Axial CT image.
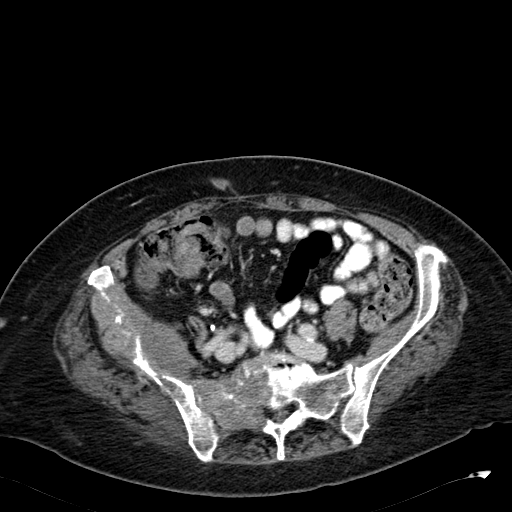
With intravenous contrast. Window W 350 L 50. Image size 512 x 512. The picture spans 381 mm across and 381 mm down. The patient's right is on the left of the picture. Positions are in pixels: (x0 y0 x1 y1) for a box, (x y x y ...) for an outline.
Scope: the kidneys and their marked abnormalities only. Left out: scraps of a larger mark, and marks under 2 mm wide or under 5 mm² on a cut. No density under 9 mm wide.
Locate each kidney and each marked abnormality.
No kidney is on this slice, which lies roughly 5 cm below the level of the kidneys.